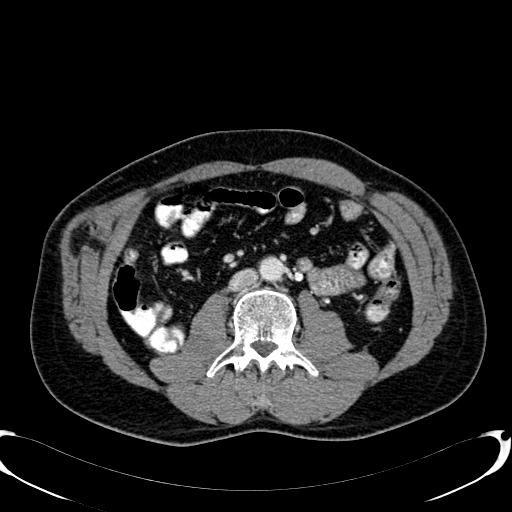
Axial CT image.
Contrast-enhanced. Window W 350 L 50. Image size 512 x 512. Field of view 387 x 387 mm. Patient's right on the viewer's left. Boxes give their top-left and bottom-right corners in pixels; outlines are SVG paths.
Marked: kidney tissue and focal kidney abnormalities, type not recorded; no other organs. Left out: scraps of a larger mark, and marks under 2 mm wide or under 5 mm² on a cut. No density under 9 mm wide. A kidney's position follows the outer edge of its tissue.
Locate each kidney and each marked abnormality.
No kidney is on this slice, which lies less than 3 cm below the level of the kidney.